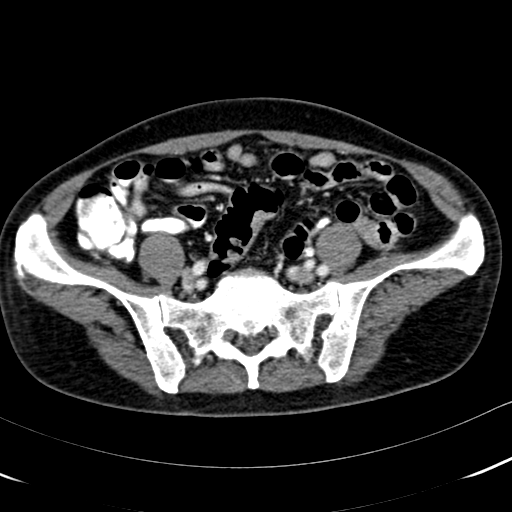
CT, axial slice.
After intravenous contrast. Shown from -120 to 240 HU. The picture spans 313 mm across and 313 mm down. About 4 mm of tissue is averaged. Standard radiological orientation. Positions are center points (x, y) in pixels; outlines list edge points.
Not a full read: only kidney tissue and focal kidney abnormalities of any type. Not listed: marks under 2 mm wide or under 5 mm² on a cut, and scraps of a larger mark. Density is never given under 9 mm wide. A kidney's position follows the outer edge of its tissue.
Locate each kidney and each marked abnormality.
This slice is roughly 8 cm below the level of the kidneys and shows no kidney.